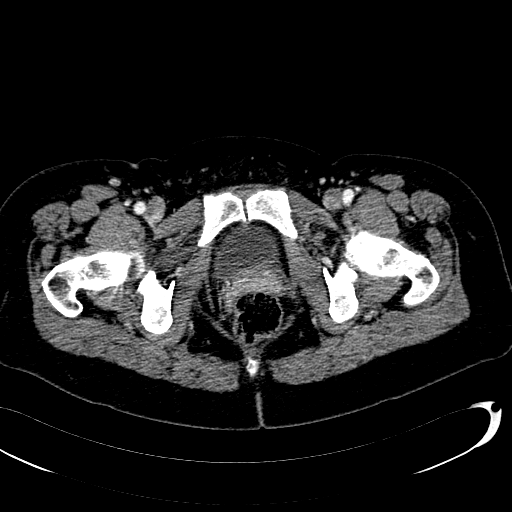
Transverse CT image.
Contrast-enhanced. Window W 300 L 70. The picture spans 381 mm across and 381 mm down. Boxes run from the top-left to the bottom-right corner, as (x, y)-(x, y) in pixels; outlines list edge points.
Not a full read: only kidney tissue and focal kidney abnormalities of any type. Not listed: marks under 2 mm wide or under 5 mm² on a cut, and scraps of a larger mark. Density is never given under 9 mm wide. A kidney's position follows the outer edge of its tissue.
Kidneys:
No kidney is on this slice, which lies roughly 17 cm below the level of the kidneys.